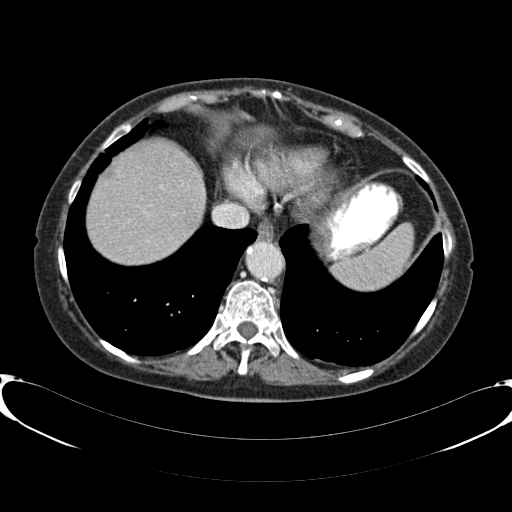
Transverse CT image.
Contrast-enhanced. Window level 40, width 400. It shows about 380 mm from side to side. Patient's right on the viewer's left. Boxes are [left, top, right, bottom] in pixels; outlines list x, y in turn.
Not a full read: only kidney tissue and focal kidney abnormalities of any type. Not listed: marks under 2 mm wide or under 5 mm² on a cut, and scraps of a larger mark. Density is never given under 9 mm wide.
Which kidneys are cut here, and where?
No kidney is on this slice, which lies about 8 cm above the level of the kidney.
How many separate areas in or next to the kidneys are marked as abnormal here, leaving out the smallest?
None.